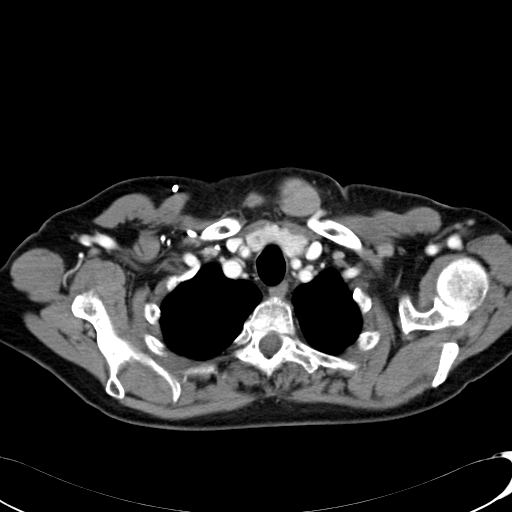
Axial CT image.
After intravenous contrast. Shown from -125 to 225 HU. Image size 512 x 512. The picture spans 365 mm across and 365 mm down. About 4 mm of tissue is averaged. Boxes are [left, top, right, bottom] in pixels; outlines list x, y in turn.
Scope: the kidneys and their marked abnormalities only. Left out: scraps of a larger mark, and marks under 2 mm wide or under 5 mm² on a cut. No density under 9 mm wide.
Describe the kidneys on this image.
No kidney is on this slice, which lies roughly 22 cm above the level of the kidneys.